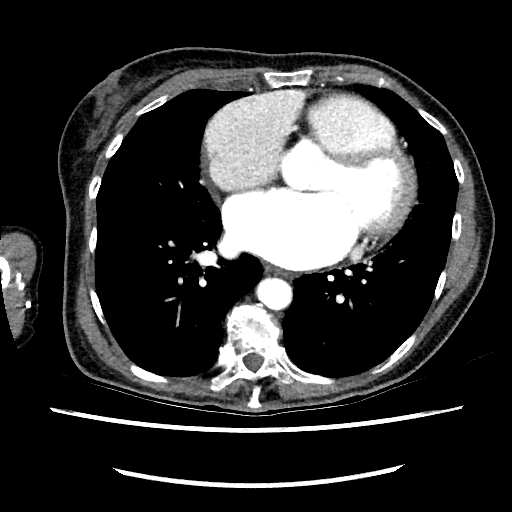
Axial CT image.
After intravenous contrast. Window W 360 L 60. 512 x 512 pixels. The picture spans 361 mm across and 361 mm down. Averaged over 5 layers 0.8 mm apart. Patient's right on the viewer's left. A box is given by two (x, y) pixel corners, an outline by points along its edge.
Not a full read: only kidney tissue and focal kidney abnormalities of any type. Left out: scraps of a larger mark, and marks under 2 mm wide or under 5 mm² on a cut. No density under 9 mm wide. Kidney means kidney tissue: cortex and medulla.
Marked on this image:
The slice lies above the level of the kidneys, by roughly 6 cm; no kidney tissue is cut.